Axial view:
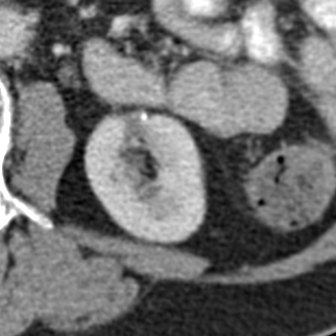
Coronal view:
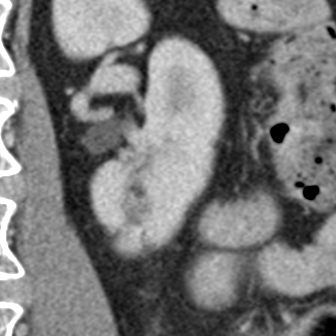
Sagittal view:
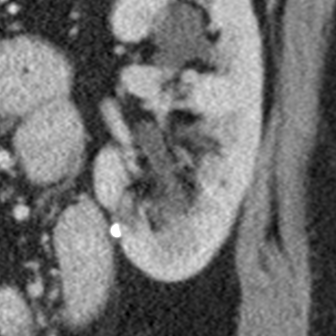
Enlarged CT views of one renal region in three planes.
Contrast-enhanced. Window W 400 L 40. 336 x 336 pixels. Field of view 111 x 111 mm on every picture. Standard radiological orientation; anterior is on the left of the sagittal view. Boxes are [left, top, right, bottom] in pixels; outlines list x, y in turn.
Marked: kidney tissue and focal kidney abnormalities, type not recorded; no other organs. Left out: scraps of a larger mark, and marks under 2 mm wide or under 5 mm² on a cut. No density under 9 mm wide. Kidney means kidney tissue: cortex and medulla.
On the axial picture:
Left kidney tissue: [80, 108, 209, 247]; the slice crosses its lower third.
[{"finding": "lesion", "kidney": "left", "site": "anterior part", "size": "8 by 6 mm", "location": "[123, 110, 145, 139]"}]
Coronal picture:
Left kidney tissue: in two parts, outline [52, 0, 142, 0, 148, 9, 150, 20, 146, 33, 133, 42, 96, 57, 72, 59, 65, 54, 53, 33] and outline [172, 37, 182, 38, 192, 43, 204, 53, 211, 63, 220, 82, 224, 98, 223, 124, 215, 144, 215, 156, 210, 178, 188, 211, 179, 232, 161, 244, 151, 248, 145, 248, 136, 254, 128, 254, 117, 246, 116, 236, 106, 230, 99, 222, 91, 203, 90, 183, 96, 171, 105, 162, 112, 159, 134, 160, 139, 155, 140, 146, 143, 142, 143, 126, 146, 121, 145, 97, 149, 86, 150, 57, 161, 42] (partly outside the picture).
[{"finding": "lesion", "kidney": "left", "site": "lower third", "size": "7 by 7 mm", "location": "[123, 207, 146, 231]"}]
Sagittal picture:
Left kidney tissue: in three parts, outline [108, 147, 119, 149, 125, 157, 127, 163, 129, 192, 135, 207, 135, 213, 118, 207, 107, 208, 97, 201, 94, 189, 94, 168, 98, 156], outline [118, 0, 170, 0, 155, 17, 148, 35, 131, 42, 120, 39, 112, 31, 111, 16, 114, 6] and outline [211, 0, 254, 1, 261, 35, 264, 80, 263, 119, 260, 144, 256, 151, 248, 187, 234, 226, 210, 262, 197, 273, 182, 281, 160, 281, 151, 277, 130, 262, 123, 251, 122, 231, 126, 228, 134, 228, 139, 222, 155, 231, 159, 228, 162, 216, 166, 212, 170, 210, 181, 210, 185, 212, 190, 210, 201, 177, 201, 156, 206, 153, 216, 152, 220, 148, 220, 146, 214, 140, 201, 132, 198, 117, 178, 84, 185, 79, 202, 76, 218, 76, 222, 73, 217, 65, 217, 41, 219, 33, 212, 23] (partly outside the picture).
[{"finding": "lesion", "kidney": "left", "site": "anterior lower third", "size": "12 by 7 mm", "location": "[108, 205, 145, 231]"}]
Axial [123, 110, 145, 139], coronal [123, 207, 146, 231] and sagittal [108, 205, 145, 231] show the same lesion: left kidney, anterior lower third, transverse 6 mm, AP 11 mm, craniocaudal 7 mm.